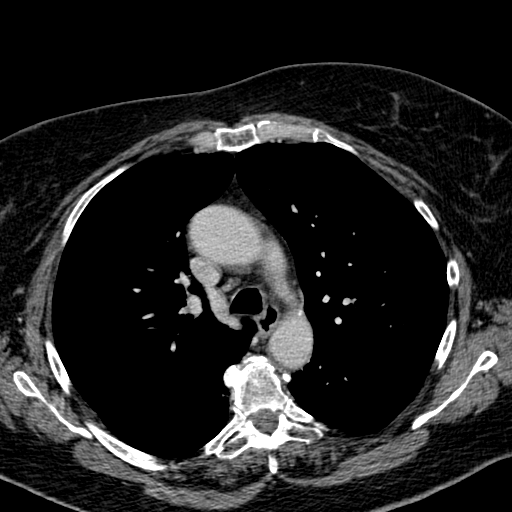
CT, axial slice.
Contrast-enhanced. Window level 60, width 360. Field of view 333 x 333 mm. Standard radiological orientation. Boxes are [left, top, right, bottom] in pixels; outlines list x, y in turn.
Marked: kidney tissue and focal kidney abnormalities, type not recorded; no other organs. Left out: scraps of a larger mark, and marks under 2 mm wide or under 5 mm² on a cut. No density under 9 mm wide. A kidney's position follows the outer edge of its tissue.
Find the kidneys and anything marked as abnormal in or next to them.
No kidney is on this slice, which lies about 16 cm above the level of the kidneys.